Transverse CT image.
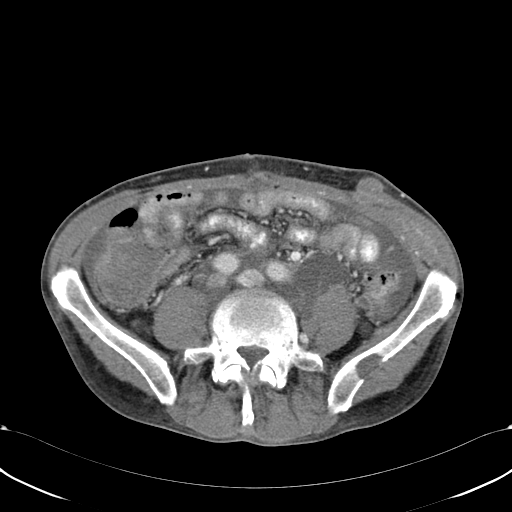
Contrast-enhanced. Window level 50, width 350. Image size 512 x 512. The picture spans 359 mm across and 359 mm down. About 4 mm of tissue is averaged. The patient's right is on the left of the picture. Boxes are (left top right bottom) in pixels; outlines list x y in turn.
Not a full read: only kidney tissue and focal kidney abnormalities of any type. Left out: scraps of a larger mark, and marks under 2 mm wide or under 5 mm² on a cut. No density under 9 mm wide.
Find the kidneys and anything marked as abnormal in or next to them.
No kidney is on this slice, which lies less than 3 cm below the level of the kidney.